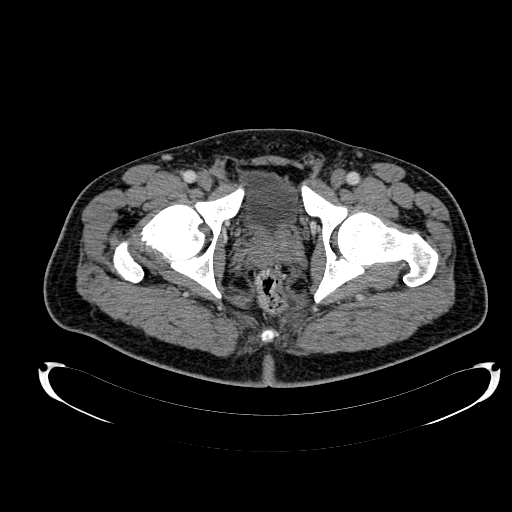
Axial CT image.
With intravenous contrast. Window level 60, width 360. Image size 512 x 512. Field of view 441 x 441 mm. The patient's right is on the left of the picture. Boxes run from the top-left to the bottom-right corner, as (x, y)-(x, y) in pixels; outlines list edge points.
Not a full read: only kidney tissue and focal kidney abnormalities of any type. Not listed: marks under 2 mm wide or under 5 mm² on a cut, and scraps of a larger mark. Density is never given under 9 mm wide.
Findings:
No kidney is on this slice, which lies roughly 17 cm below the level of the kidneys.